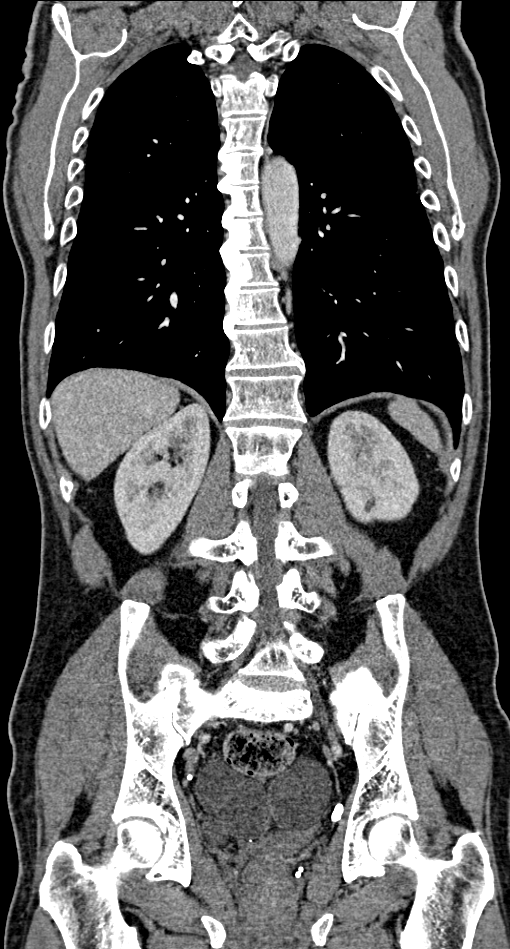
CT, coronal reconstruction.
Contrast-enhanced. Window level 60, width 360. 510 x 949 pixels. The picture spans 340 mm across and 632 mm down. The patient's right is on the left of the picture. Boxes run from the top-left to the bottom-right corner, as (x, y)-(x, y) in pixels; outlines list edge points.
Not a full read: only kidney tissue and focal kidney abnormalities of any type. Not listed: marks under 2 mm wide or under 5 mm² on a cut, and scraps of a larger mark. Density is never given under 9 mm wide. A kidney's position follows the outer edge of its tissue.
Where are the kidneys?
Right kidney tissue: (112, 404)-(212, 556). The left renal parenchyma is at (326, 408)-(420, 521).
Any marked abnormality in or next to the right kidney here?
No. No focal abnormality is marked in the right kidney on this image.
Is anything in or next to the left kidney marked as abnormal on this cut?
No. No focal abnormality is marked in the left kidney on this image.